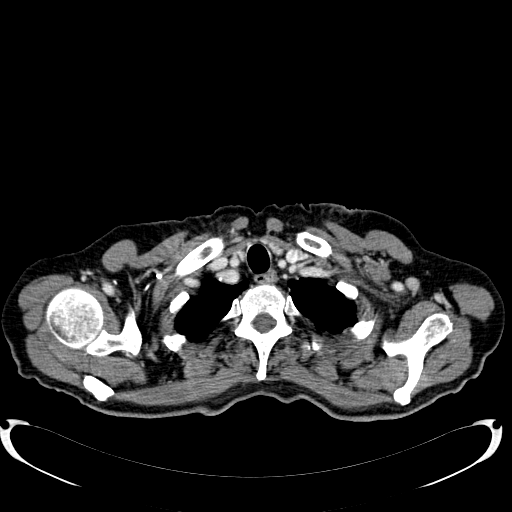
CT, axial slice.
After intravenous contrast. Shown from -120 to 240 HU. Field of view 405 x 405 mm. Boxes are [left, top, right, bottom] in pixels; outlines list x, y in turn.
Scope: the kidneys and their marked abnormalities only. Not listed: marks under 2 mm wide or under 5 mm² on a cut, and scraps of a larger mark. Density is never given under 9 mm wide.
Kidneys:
No kidney is on this slice, which lies about 28 cm above the level of the kidney.